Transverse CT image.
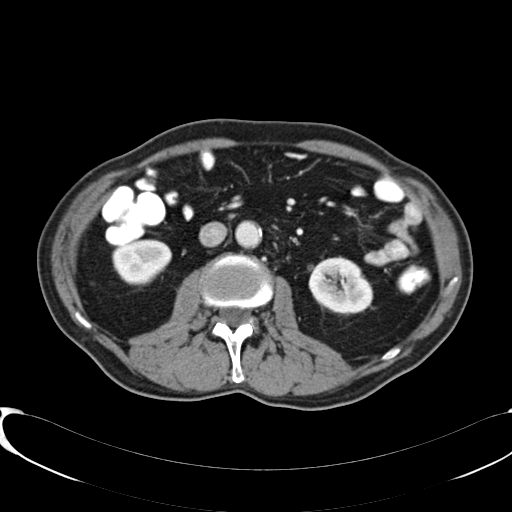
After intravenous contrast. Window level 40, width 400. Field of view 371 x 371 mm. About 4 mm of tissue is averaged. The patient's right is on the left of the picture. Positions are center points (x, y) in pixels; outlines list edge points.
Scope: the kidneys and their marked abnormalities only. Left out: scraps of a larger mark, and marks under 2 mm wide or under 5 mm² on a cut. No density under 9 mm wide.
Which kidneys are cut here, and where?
Right kidney tissue: outline (145, 240) (155, 240) (166, 244) (168, 249) (171, 251) (170, 262) (168, 263) (166, 268) (162, 270) (159, 275) (155, 279) (151, 280) (149, 283) (128, 283) (117, 272) (116, 265) (113, 260) (113, 254) (116, 252) (116, 250) (118, 250) (121, 247) (125, 247) (128, 244), cut through its lower pole. Left kidney tissue: outline (339, 257) (348, 259) (349, 261) (359, 266) (362, 270) (364, 278) (367, 280) (370, 284) (371, 289) (373, 290) (373, 299) (371, 300) (370, 306) (368, 306) (362, 312) (338, 313) (331, 311) (330, 309) (326, 308) (325, 306) (316, 301) (316, 299) (313, 297) (311, 289) (309, 288) (309, 279) (311, 278) (315, 266) (318, 265) (324, 259); the slice crosses its lower pole.
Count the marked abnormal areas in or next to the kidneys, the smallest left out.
None.
No focal abnormality is marked in either kidney on this image.